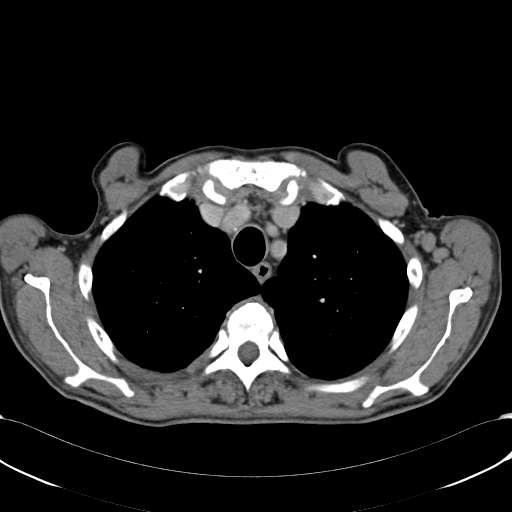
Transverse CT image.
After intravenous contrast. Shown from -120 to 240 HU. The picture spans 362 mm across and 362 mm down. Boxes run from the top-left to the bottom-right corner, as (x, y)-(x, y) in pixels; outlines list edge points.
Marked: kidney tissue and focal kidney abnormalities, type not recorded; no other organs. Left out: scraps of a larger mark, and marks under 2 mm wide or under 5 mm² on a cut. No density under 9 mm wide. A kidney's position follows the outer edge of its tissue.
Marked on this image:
This slice is roughly 24 cm above the level of the kidneys and shows no kidney.